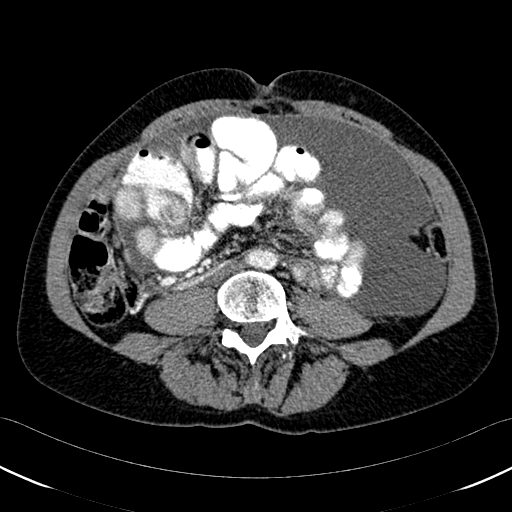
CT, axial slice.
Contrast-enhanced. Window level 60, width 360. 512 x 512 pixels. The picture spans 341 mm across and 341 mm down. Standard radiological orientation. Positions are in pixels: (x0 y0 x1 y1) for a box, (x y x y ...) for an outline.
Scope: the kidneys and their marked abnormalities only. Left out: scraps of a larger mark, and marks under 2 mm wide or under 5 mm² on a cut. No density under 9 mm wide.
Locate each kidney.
The slice lies below the level of the kidneys, by about 3 cm; no kidney tissue is cut.
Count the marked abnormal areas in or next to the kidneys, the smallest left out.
None.